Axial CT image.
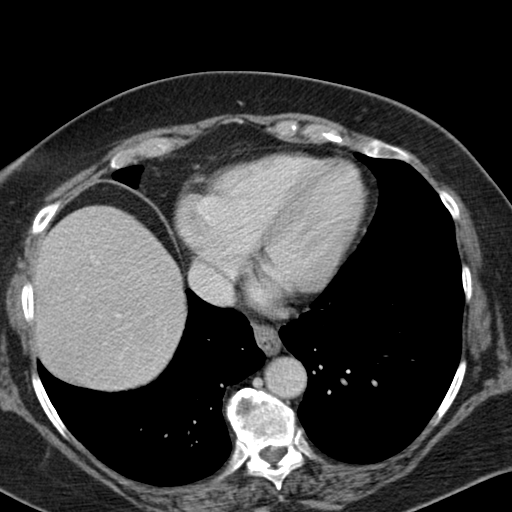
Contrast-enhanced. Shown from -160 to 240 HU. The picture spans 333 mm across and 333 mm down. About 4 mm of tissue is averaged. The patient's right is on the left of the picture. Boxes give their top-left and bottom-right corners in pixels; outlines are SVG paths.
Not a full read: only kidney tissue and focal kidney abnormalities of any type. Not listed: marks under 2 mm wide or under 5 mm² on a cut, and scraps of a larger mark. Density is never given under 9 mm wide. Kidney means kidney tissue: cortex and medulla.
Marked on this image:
No kidney is on this slice, which lies roughly 7 cm above the level of the kidneys.